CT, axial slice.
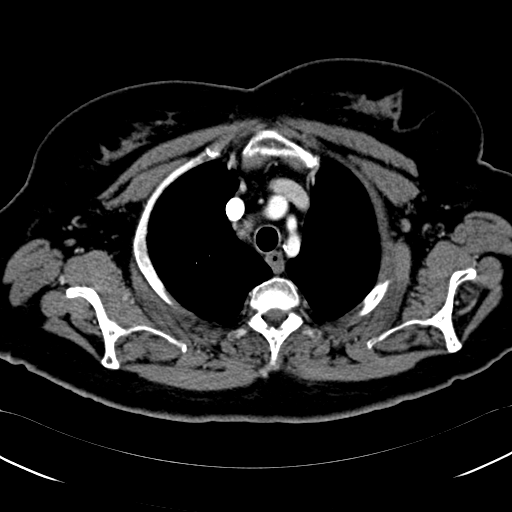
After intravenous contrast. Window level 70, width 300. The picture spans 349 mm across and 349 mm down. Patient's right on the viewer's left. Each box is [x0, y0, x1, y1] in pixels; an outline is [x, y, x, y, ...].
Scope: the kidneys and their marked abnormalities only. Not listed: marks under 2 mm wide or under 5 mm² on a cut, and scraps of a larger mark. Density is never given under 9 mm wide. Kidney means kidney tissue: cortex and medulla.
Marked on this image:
No kidney is on this slice, which lies roughly 18 cm above the level of the kidneys.